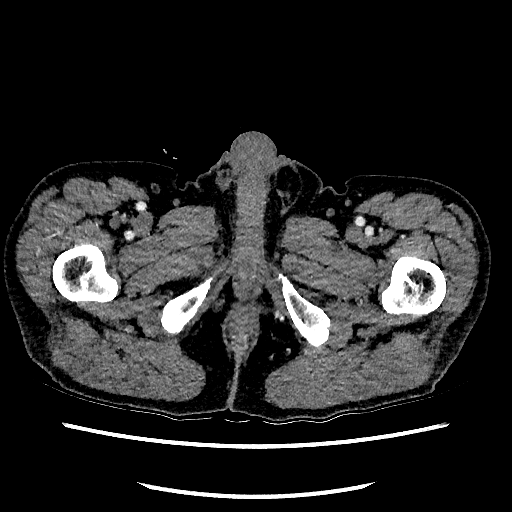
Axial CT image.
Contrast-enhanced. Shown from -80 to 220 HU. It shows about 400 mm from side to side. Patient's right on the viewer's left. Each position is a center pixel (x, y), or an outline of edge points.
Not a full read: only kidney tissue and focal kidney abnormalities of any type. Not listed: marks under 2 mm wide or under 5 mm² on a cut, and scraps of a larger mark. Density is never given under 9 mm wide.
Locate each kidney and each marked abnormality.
This slice is about 25 cm below the level of the kidneys and shows no kidney.